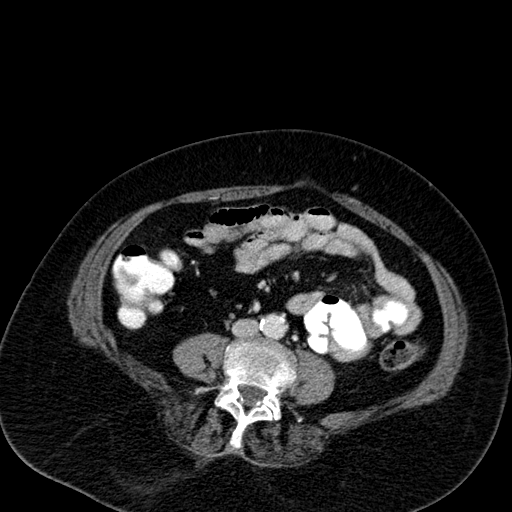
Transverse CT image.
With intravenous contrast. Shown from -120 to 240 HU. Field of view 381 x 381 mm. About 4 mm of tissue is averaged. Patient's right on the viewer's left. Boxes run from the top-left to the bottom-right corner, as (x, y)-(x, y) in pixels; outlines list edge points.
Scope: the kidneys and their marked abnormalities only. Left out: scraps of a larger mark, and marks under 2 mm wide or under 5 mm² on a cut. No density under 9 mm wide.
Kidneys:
No kidney is on this slice, which lies less than 3 cm below the level of the kidneys.